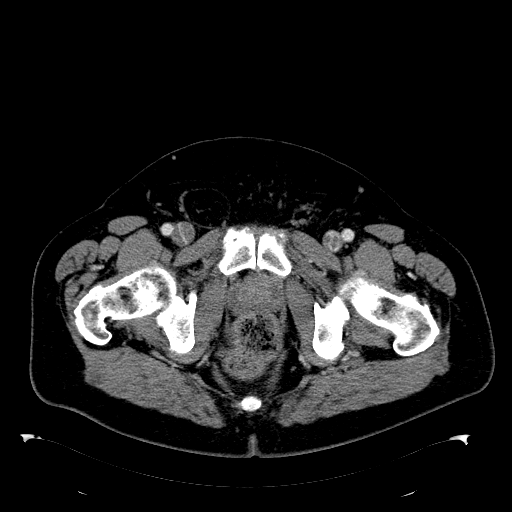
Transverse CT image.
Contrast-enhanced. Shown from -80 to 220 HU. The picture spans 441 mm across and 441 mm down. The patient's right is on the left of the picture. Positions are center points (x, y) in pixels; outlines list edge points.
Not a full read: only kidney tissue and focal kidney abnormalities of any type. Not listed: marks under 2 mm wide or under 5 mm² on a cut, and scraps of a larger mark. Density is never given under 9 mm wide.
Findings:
The slice lies below the level of the kidneys, by roughly 20 cm; no kidney tissue is cut.